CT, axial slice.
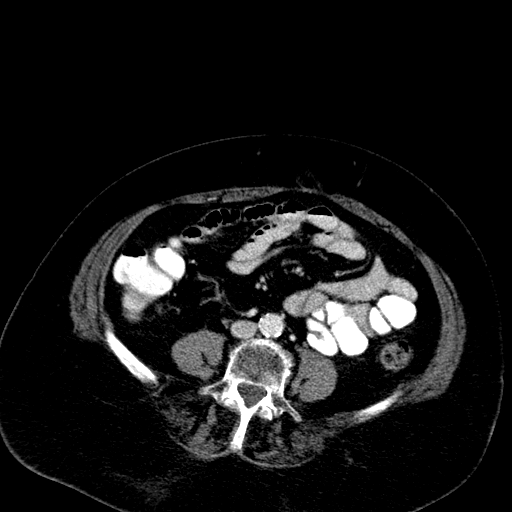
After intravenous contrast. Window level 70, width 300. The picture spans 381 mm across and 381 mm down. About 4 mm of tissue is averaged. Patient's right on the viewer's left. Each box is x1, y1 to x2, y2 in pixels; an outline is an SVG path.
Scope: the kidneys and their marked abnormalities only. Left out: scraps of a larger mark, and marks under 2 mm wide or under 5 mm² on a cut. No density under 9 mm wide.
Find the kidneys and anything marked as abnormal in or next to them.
No kidney is on this slice, which lies less than 3 cm below the level of the kidneys.